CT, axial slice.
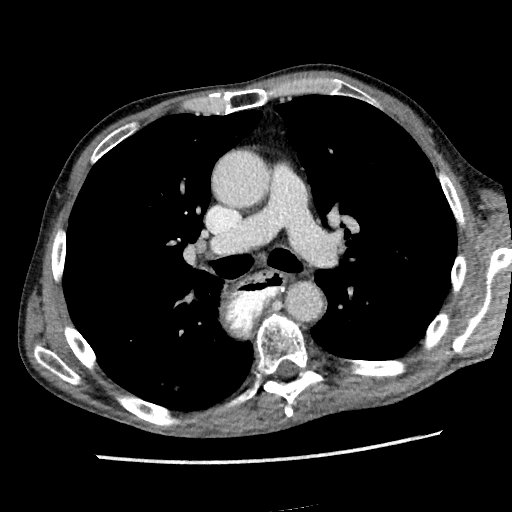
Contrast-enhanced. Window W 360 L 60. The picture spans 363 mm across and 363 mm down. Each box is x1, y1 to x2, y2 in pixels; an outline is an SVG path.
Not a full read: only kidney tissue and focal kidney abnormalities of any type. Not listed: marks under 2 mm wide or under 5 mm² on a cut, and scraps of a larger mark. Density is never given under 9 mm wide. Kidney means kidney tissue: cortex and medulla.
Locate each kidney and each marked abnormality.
No kidney is on this slice, which lies roughly 11 cm above the level of the kidneys.